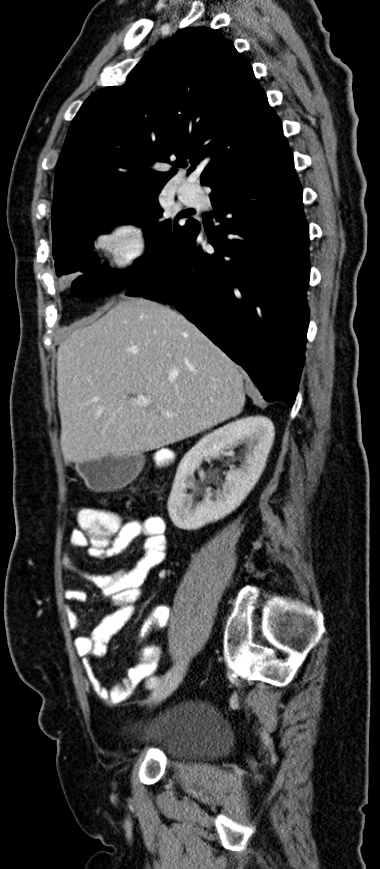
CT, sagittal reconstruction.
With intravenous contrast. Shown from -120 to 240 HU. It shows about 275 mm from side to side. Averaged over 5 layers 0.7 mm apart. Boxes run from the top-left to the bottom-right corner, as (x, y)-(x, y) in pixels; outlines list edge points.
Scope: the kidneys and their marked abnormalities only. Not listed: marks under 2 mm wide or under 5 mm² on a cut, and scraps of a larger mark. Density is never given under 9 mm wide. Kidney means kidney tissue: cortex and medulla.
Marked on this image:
Right kidney (166, 414)-(277, 533).
No focal abnormality is marked in the right kidney on this image.